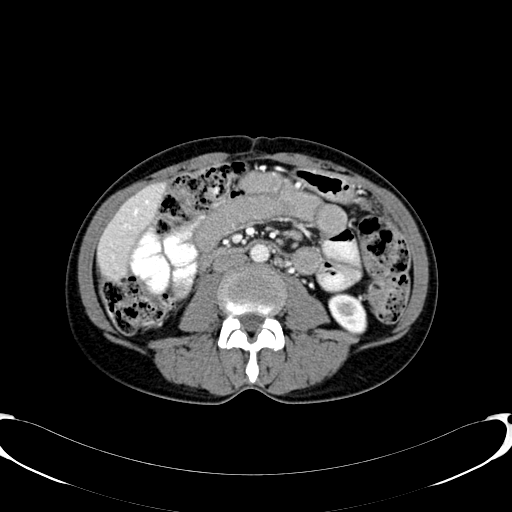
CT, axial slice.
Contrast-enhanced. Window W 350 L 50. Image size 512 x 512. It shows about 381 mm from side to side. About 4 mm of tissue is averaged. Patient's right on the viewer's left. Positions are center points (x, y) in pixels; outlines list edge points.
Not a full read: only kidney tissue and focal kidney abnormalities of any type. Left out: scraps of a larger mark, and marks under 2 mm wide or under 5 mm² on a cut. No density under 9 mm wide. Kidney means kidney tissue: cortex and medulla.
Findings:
No right kidney on this image. Left kidney tissue: outline (336, 294) (348, 294) (349, 296) (356, 298) (360, 302) (361, 305) (363, 306) (364, 311) (366, 312) (367, 317) (366, 331) (361, 333) (360, 335) (356, 335) (355, 333) (347, 331) (337, 323) (332, 316) (331, 310) (329, 309) (329, 300), cut through its lower pole.
No lesion is recorded in the left kidney on this cut.